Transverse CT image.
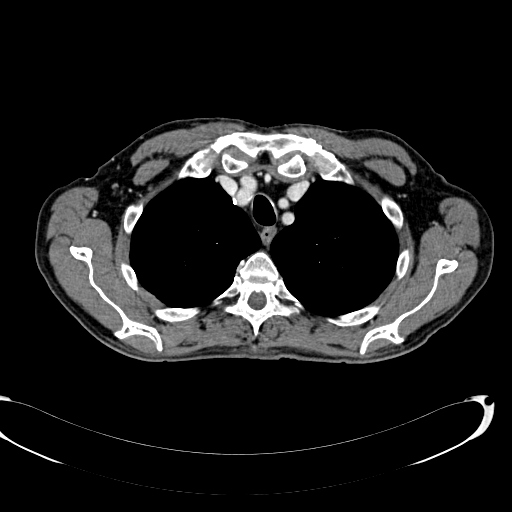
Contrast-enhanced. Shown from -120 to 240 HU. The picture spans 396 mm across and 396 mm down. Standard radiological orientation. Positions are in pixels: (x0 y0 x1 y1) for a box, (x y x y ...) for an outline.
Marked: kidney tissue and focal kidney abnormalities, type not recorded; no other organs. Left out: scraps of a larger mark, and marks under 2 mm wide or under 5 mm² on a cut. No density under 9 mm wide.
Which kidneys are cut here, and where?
No kidney is on this slice, which lies roughly 22 cm above the level of the kidney.
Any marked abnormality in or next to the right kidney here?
No.
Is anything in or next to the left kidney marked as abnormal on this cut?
No.